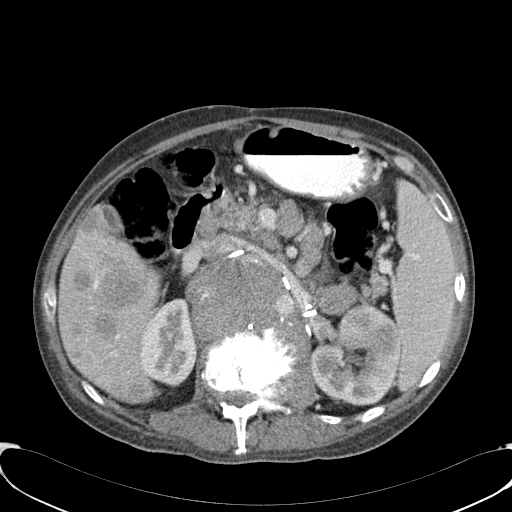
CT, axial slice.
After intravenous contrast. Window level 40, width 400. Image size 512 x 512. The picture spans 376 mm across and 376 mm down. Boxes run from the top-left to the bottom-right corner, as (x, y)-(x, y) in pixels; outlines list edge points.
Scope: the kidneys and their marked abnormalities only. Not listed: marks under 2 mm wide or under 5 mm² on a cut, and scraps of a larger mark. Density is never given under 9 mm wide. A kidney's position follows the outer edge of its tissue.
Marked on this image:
The right renal parenchyma is at (141, 298)-(197, 386); the slice crosses its upper third. The left renal parenchyma is at (310, 304)-(402, 407).
No focal abnormality is marked in either kidney on this image.